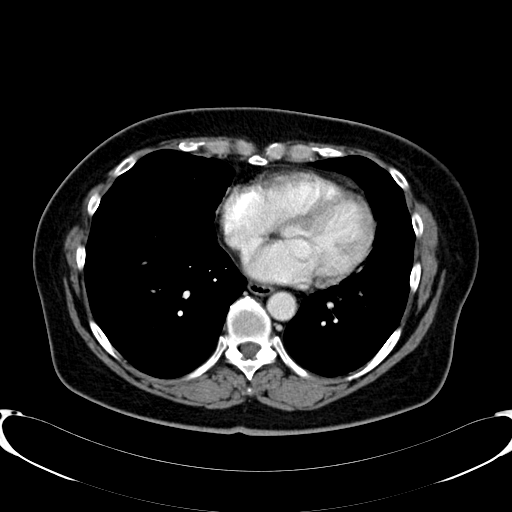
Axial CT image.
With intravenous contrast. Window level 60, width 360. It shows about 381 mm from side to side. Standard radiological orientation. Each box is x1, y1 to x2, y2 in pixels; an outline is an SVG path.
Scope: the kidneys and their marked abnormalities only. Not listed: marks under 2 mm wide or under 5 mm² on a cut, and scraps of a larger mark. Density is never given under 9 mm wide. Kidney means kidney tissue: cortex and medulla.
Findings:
This slice is about 10 cm above the level of the kidneys and shows no kidney.